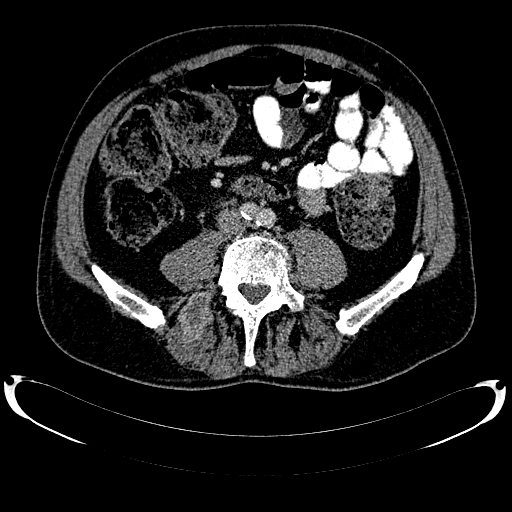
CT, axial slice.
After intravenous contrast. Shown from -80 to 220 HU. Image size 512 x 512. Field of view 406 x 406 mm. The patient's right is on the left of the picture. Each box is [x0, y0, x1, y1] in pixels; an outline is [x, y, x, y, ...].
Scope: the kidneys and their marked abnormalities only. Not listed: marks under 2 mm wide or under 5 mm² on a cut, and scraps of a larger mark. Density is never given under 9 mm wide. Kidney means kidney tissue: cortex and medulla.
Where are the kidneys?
This slice is less than 3 cm below the level of the kidneys and shows no kidney.
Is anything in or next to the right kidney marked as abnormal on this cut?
No.
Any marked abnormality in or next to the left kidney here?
No.